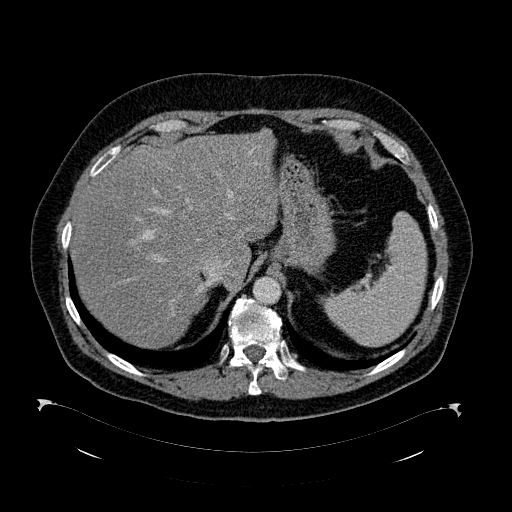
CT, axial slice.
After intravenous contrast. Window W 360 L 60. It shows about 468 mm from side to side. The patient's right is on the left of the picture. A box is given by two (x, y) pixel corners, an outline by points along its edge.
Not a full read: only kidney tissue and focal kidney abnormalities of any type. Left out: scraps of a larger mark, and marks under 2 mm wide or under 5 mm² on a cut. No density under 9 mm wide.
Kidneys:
This slice is roughly 3 cm above the level of the kidneys and shows no kidney.